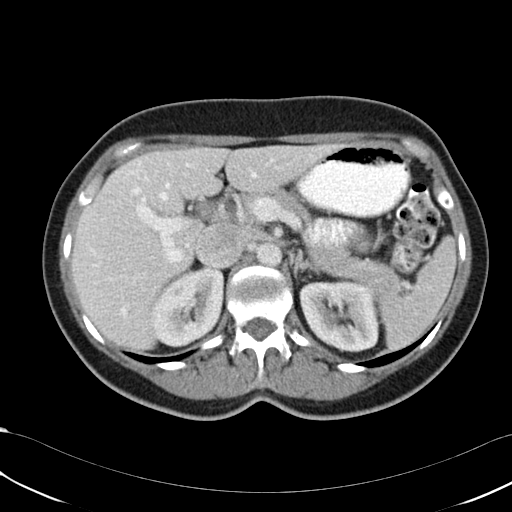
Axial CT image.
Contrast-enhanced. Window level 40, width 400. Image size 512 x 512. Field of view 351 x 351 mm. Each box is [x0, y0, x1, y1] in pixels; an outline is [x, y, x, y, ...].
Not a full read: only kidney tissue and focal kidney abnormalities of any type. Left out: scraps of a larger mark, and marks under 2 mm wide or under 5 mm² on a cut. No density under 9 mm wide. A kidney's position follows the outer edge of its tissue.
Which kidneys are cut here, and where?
Right kidney tissue: outline [204, 269, 216, 269, 223, 276, 223, 303, 221, 306, 220, 317, 211, 331, 190, 344, 185, 346, 169, 346, 161, 341, 152, 324, 156, 306, 165, 290, 174, 282, 189, 273]; the slice crosses its upper pole. Left kidney tissue: outline [313, 282, 353, 283, 361, 285, 371, 291, 373, 296, 374, 310, 378, 321, 378, 339, 373, 347, 359, 351, 340, 350, 324, 343, 315, 335, 307, 322, 300, 302, 300, 290, 305, 285]; the slice crosses its upper pole.
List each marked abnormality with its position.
No focal lesion is recorded in either kidney on this cut.